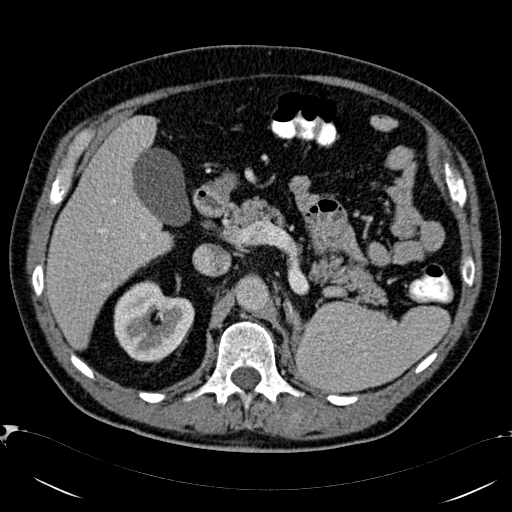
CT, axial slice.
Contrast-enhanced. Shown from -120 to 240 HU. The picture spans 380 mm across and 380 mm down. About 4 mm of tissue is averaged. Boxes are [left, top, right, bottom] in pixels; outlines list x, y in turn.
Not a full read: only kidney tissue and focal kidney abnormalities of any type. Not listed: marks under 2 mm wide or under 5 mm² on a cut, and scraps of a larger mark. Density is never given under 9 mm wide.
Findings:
The right renal parenchyma is at [113, 280, 196, 364], cut through its upper pole. The left renal fossa holds no kidney.
The right kidney shows no marked lesion here.